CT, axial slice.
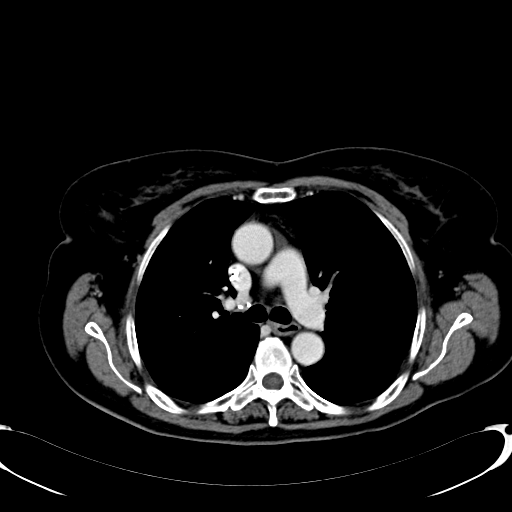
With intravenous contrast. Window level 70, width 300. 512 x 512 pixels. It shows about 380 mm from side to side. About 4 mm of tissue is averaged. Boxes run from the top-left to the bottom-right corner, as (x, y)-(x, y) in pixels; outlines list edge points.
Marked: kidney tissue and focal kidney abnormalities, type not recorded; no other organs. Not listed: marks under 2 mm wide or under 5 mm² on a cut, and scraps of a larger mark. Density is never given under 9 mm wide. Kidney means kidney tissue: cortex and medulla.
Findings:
The slice lies above the level of the kidneys, by about 16 cm; no kidney tissue is cut.